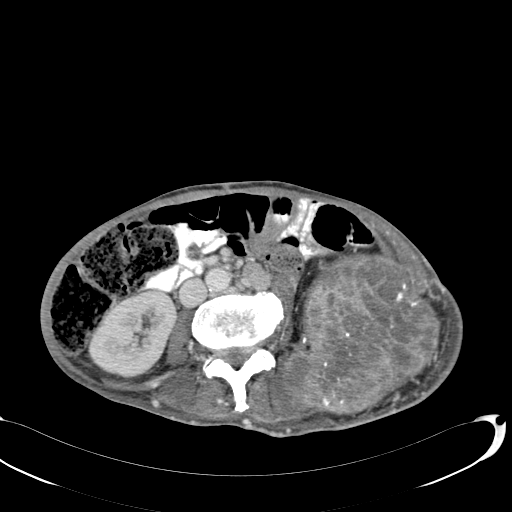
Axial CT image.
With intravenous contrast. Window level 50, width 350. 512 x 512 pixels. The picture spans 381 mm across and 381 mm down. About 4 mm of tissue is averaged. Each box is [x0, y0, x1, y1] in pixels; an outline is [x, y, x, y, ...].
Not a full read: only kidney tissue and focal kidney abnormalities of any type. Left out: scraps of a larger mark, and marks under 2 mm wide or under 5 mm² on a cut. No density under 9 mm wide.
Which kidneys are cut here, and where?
The right renal parenchyma is at [88, 290, 178, 378]; the slice crosses its lower pole. The left renal fossa holds no kidney.
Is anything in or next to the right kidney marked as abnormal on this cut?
No. No focal abnormality is recorded in the right kidney on this cut.
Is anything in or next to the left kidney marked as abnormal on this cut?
No.